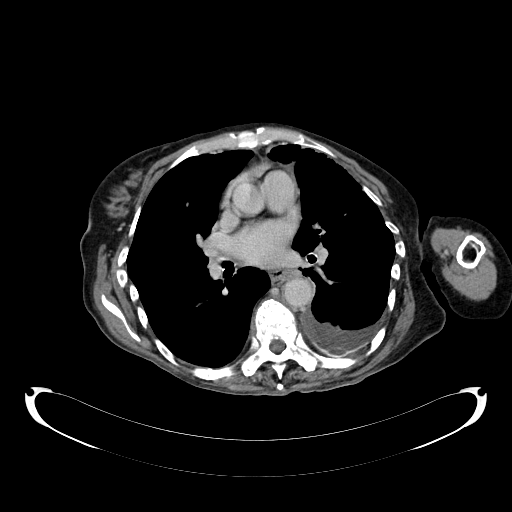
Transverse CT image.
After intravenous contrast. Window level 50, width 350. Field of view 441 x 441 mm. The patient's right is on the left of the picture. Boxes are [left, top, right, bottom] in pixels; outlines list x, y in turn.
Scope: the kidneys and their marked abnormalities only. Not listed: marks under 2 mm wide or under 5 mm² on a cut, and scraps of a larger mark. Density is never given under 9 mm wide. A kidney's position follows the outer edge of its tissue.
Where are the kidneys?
This slice is about 10 cm above the level of the kidneys and shows no kidney.
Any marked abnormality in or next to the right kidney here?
No.
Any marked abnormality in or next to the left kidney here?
No.